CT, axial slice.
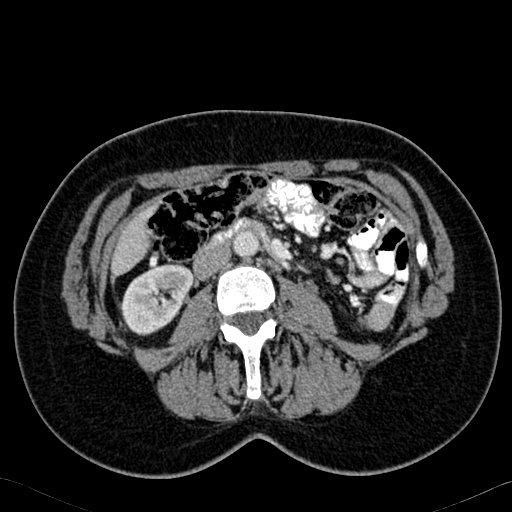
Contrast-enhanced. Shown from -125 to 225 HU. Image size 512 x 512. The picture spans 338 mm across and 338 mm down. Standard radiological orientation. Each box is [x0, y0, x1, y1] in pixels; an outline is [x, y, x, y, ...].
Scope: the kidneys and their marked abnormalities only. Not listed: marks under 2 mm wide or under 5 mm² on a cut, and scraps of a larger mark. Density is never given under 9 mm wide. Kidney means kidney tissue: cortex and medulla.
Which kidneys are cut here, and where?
Right kidney [119, 263, 195, 337]. The left kidney ends at about this level.
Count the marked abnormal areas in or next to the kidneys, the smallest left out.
None.
No focal abnormality is marked in the right kidney on this image.